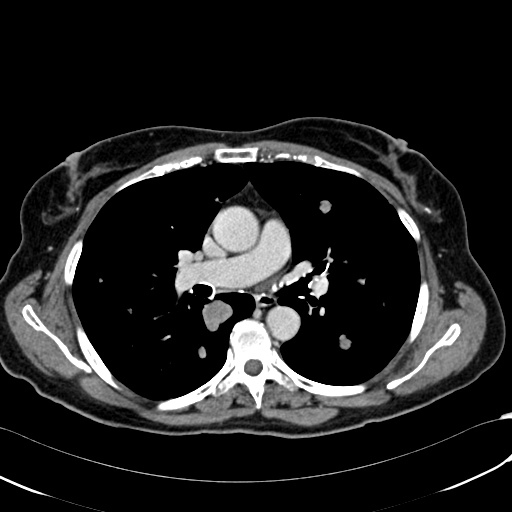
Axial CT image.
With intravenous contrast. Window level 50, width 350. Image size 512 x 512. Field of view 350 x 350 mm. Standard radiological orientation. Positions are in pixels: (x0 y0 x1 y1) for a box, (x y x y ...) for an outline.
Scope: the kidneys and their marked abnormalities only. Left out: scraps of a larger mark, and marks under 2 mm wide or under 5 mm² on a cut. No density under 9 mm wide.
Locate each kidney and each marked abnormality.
No kidney is on this slice, which lies roughly 15 cm above the level of the kidneys.